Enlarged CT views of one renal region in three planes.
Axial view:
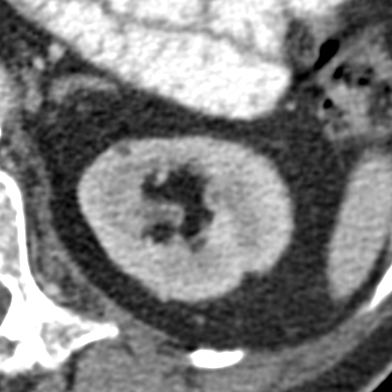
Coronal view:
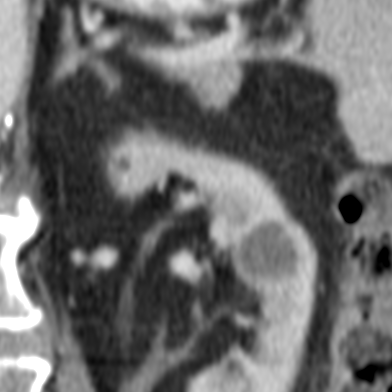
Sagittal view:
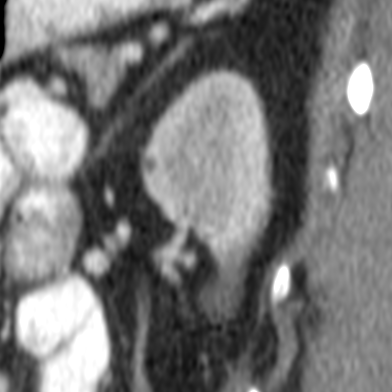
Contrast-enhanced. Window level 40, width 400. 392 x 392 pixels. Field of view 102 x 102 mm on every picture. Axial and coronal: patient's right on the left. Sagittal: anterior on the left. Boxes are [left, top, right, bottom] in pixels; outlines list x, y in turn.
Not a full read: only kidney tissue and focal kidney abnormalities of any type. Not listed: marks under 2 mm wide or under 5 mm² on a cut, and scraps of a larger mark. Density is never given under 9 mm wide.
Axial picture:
Left kidney [75, 134, 291, 304], at the level of its upper third.
Left renal focal lesion, at [111, 141, 132, 158]; under 5 mm on this cut.
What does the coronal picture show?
Left kidney tissue: outline [131, 139, 155, 139, 163, 144, 197, 151, 205, 156, 225, 158, 253, 170, 277, 195, 281, 206, 310, 244, 317, 263, 313, 305, 301, 357, 297, 363, 297, 372, 289, 391, 189, 391, 193, 379, 199, 372, 218, 361, 245, 357, 255, 342, 258, 305, 244, 290, 239, 274, 260, 275, 290, 272, 295, 266, 296, 254, 283, 231, 273, 224, 261, 227, 248, 234, 235, 250, 227, 252, 210, 218, 206, 202, 195, 186, 180, 176, 172, 176, 160, 187, 144, 193, 136, 199, 122, 198, 114, 191, 111, 175, 113, 172, 123, 174, 129, 166, 129, 161, 126, 158, 122, 158, 114, 162, 112, 157, 115, 147] (cut off by the picture's edge).
Focal lesion of the left kidney, at [114, 155, 132, 177]; smaller than 5 mm in this plane. Focal lesion of the left kidney, middle third, 17 x 14 mm, at [228, 221, 299, 278].
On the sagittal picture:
Left kidney [140, 65, 274, 281].
Left renal focal lesion, at [141, 157, 157, 178]; smaller than 5 mm in this plane. Focal lesion of the left kidney, 12 x 10 mm, at [197, 277, 243, 325].
The focal lesion at [111, 141, 132, 158] (axial), [114, 155, 132, 177] (coronal) and [141, 157, 157, 178] (sagittal) is one and the same: left kidney, anteromedial upper third, axial size under 5 mm.